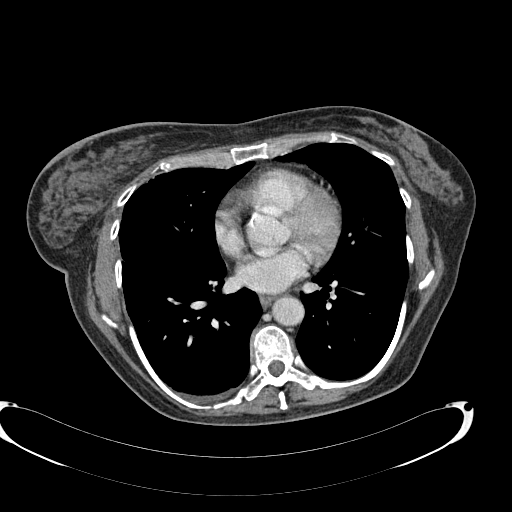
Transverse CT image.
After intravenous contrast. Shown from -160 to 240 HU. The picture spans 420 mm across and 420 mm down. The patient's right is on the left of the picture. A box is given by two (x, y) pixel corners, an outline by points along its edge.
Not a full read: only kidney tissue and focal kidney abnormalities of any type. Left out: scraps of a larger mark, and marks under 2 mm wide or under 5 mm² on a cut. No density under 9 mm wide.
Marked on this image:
No kidney is on this slice, which lies about 10 cm above the level of the kidneys.